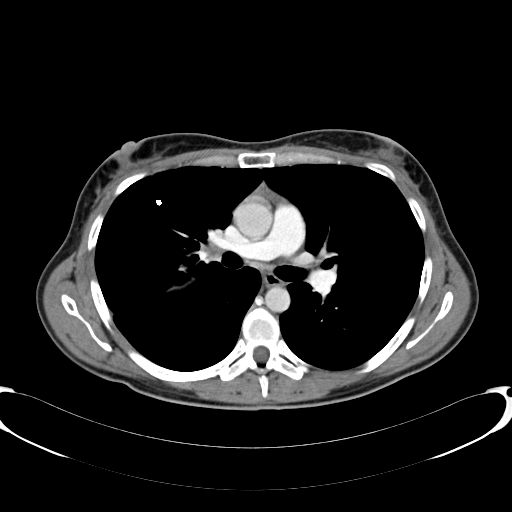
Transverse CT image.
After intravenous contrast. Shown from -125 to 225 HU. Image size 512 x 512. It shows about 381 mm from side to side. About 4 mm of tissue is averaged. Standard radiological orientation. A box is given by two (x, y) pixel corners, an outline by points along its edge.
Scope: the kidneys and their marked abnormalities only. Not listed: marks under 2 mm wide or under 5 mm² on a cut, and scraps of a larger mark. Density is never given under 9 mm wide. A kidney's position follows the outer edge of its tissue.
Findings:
The slice lies above the level of the kidneys, by about 14 cm; no kidney tissue is cut.